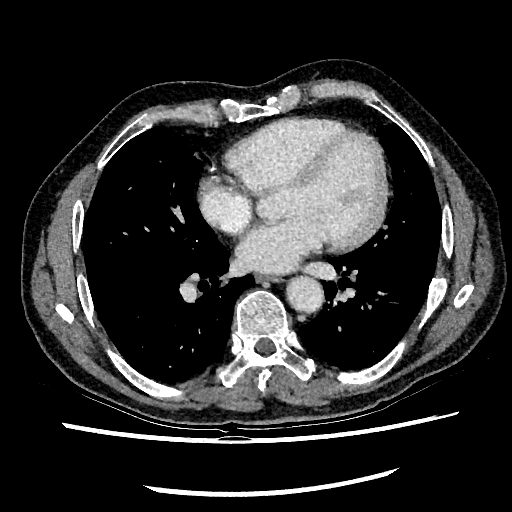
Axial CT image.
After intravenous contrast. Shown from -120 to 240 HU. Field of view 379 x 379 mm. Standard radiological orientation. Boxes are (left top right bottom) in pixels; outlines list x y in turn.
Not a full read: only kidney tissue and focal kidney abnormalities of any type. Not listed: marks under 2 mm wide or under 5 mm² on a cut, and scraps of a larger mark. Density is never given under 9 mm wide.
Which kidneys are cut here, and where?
This slice is roughly 12 cm above the level of the kidneys and shows no kidney.
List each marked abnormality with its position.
None.